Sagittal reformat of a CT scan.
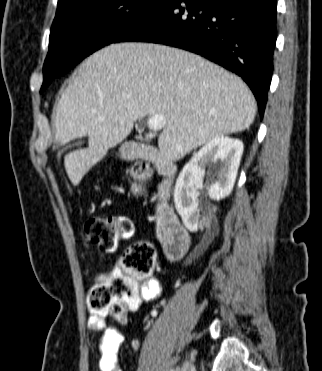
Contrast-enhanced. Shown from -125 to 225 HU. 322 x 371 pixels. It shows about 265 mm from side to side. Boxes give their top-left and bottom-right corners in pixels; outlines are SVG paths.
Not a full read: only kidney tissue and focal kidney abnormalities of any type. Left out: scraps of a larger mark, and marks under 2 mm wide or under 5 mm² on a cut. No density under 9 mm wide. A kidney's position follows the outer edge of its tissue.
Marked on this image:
Right kidney x1=172 y1=134 x2=245 y2=235.
No focal lesion is recorded in the right kidney on this cut.